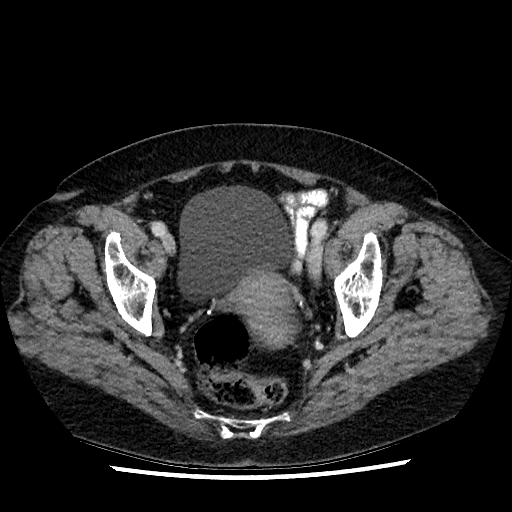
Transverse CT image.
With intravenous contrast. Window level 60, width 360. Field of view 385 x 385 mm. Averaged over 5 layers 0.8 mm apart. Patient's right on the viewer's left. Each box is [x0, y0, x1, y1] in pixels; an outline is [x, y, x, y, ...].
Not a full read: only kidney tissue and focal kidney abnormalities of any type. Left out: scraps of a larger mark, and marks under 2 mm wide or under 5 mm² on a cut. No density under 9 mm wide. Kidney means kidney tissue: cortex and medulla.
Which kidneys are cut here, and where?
This slice is roughly 14 cm below the level of the kidneys and shows no kidney.
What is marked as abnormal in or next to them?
None.